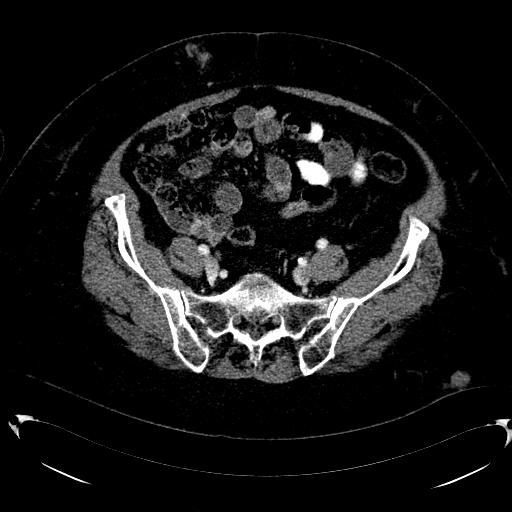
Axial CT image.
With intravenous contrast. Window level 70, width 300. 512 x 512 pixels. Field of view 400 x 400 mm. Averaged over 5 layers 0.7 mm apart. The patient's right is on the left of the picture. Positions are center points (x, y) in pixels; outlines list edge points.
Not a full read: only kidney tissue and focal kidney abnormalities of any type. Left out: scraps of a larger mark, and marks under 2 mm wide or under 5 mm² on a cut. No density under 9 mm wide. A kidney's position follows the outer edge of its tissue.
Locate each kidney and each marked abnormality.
The slice lies below the level of the kidneys, by about 5 cm; no kidney tissue is cut.